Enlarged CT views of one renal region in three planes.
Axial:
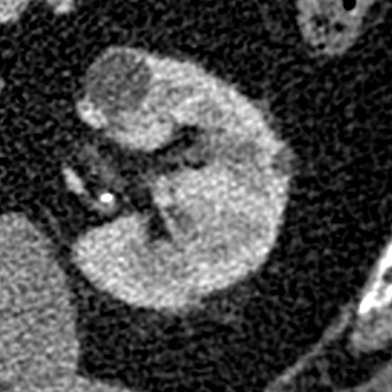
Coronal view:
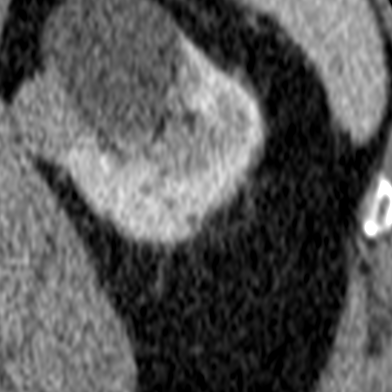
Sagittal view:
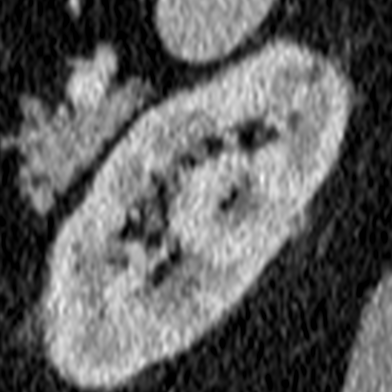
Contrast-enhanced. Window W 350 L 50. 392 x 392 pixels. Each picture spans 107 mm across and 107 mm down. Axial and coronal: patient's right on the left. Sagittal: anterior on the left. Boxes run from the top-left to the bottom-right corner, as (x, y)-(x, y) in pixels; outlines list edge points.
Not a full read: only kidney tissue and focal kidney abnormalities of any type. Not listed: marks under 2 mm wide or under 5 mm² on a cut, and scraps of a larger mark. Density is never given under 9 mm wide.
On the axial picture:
Left kidney tissue: outline (146, 52) (168, 60) (187, 63) (230, 86) (262, 115) (270, 126) (273, 135) (279, 141) (281, 151) (273, 156) (270, 162) (271, 168) (274, 171) (292, 175) (290, 191) (287, 196) (287, 211) (282, 219) (279, 239) (267, 260) (244, 280) (237, 281) (224, 289) (202, 295) (194, 287) (191, 287) (187, 294) (186, 306) (136, 306) (116, 298) (89, 277) (81, 266) (76, 252) (78, 241) (87, 232) (93, 232) (102, 226) (110, 226) (128, 217) (138, 218) (152, 235) (160, 237) (166, 234) (175, 225) (176, 198) (190, 189) (190, 178) (204, 164) (204, 148) (201, 144) (201, 136) (194, 129) (180, 126) (172, 131) (165, 131) (156, 125) (153, 120) (123, 119) (123, 114) (128, 111) (136, 111) (149, 93) (152, 70) (143, 58), at the level of its middle third.
- Focal lesion of the left kidney, anteromedial part, 20 x 18 mm, outline (110, 51) (134, 51) (140, 54) (152, 69) (150, 91) (141, 107) (137, 111) (120, 114) (114, 120) (93, 108) (84, 96) (84, 74) (95, 60); average density 5 HU, near water density.
- The left kidney has a focal lesion of 5 x 4 mm, posterior part, at (185, 285)-(203, 308).
- Left renal focal lesion, outline (243, 134) (249, 134) (252, 137) (255, 137) (256, 141) (261, 146) (262, 151) (261, 154) (258, 157) (255, 157) (252, 160) (246, 160) (243, 163) (234, 163) (230, 159) (230, 147) (232, 145) (233, 141) (237, 137) (240, 137); seen only at its margin on this cut.
- The left kidney has a focal lesion of 8 x 7 mm, outline (282, 149) (292, 149) (293, 152) (296, 155) (296, 158) (299, 161) (299, 170) (295, 174) (282, 174) (280, 172) (273, 171) (271, 169) (270, 161) (273, 158) (273, 155) (276, 152) (278, 152).
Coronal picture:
Left kidney tissue: outline (183, 36) (222, 71) (250, 92) (263, 124) (263, 142) (261, 147) (251, 152) (255, 164) (238, 191) (208, 218) (202, 219) (196, 215) (189, 216) (187, 219) (188, 234) (183, 240) (147, 241) (107, 219) (90, 203) (81, 191) (80, 186) (62, 169) (60, 162) (76, 151) (75, 146) (84, 129) (89, 129) (100, 143) (110, 147) (120, 138) (129, 137) (137, 132) (148, 132) (155, 126) (165, 107) (170, 90) (183, 74) (185, 59) (181, 41).
- Left renal focal lesion, outline (62, 0) (154, 1) (173, 19) (181, 36) (185, 54) (184, 70) (182, 77) (171, 90) (167, 104) (152, 131) (140, 132) (128, 138) (122, 138) (109, 148) (100, 144) (86, 129) (77, 143) (76, 153) (68, 159) (36, 160) (27, 152) (27, 146) (21, 140) (11, 106) (18, 96) (21, 84) (35, 81) (40, 74) (51, 82) (56, 79) (54, 70) (45, 58) (43, 35) (49, 18); partly outside the picture.
- The left kidney has a focal lesion of 5 x 4 mm, lateral part, at (185, 213)-(203, 236).
- Left renal focal lesion, at (249, 147)-(265, 160); under 5 mm on this cut.
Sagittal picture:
Left kidney (40, 36)-(356, 391).
- Focal lesion of the left kidney, posterior part, 6 x 4 mm, at (286, 213)-(309, 237).
The focal lesion at (185, 285)-(203, 308) (axial), (185, 213)-(203, 236) (coronal) and (286, 213)-(309, 237) (sagittal) is one and the same: left kidney, posterior part, at the junction of the middle third and upper third, transverse 4 mm, AP 5 mm, craniocaudal 5 mm.